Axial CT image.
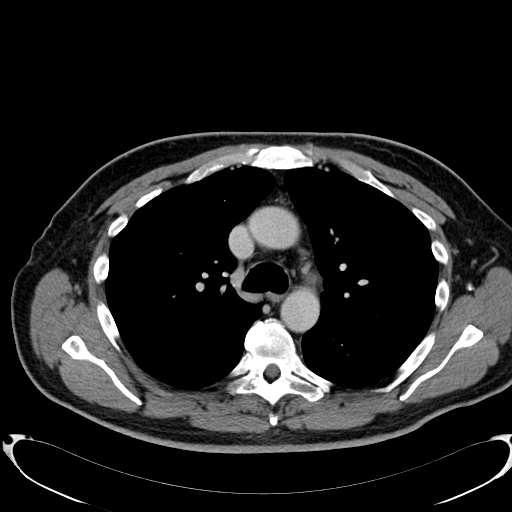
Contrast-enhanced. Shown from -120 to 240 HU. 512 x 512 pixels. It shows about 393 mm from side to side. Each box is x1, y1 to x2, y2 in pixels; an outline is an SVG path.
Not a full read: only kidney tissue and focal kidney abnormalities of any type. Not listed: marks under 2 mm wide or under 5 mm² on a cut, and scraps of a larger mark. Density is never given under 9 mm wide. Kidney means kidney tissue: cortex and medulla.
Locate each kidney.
This slice is about 20 cm above the level of the kidneys and shows no kidney.
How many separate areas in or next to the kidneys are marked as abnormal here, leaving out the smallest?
None.